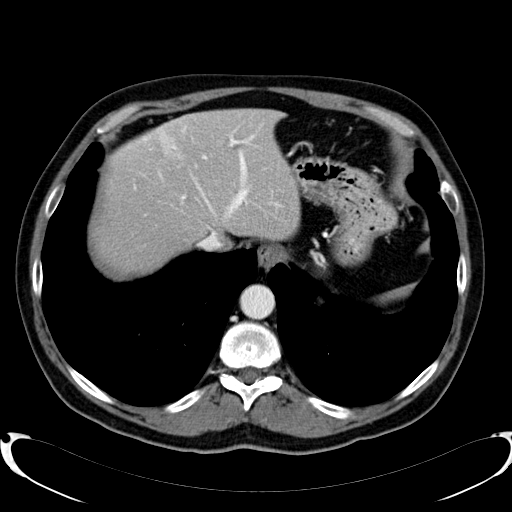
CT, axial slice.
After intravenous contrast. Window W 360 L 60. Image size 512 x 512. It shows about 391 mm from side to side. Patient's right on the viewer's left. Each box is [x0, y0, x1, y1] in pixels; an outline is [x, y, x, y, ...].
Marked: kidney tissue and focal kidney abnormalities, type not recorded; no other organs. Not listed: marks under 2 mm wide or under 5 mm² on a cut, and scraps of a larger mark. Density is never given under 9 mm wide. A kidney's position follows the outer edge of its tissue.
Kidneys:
The slice lies above the level of the kidney, by roughly 6 cm; no kidney tissue is cut.